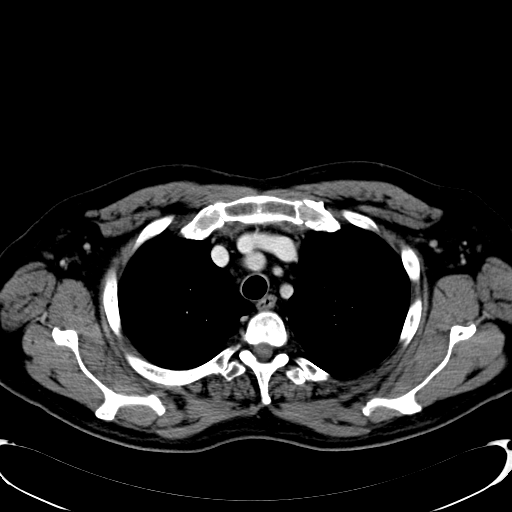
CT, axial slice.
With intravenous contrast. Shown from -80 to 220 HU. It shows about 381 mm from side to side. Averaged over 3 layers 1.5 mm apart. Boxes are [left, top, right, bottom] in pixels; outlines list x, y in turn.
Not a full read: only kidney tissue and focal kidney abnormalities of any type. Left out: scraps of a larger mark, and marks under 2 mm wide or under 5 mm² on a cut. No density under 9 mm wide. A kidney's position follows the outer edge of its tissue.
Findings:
No kidney is on this slice, which lies roughly 25 cm above the level of the kidneys.